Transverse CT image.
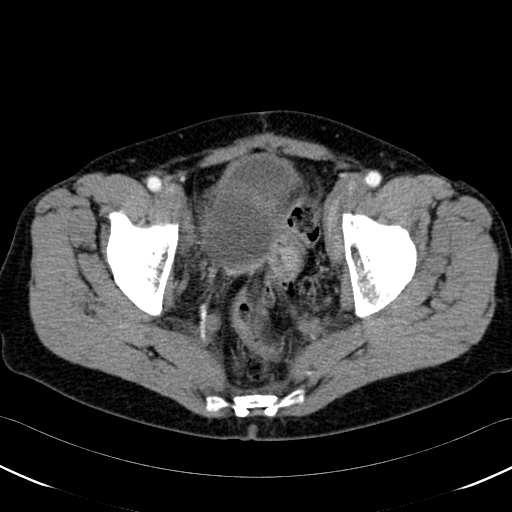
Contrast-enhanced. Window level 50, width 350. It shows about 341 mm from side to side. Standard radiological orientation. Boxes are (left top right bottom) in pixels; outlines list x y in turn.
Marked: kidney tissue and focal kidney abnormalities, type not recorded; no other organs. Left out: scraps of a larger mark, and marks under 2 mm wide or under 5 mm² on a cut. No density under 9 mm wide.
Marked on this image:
No kidney is on this slice, which lies roughly 16 cm below the level of the kidneys.